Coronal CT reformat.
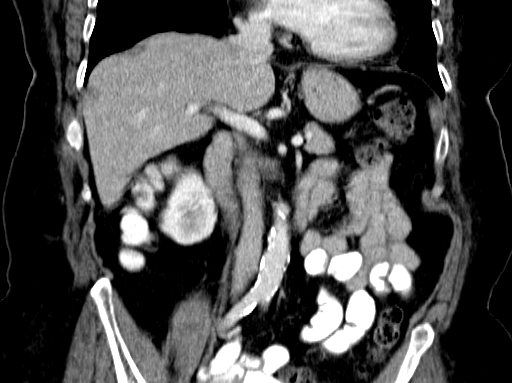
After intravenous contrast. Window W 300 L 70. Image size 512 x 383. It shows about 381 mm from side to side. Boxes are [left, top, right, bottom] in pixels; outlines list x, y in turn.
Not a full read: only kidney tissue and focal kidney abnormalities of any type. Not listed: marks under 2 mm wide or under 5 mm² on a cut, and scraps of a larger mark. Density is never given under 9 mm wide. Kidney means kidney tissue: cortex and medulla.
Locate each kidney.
The right renal parenchyma is at [159, 171, 218, 248]. No left kidney on this image.
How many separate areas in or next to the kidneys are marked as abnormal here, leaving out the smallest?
None.
The right kidney shows no marked focal abnormality here.